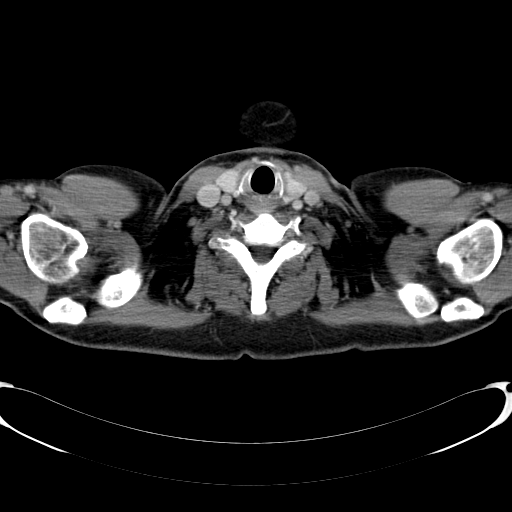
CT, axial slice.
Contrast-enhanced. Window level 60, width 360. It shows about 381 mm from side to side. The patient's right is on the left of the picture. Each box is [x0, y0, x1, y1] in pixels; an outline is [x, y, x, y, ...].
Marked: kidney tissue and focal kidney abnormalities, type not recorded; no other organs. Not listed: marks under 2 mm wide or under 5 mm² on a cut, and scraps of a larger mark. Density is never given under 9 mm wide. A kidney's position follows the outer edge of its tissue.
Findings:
This slice is roughly 26 cm above the level of the kidneys and shows no kidney.